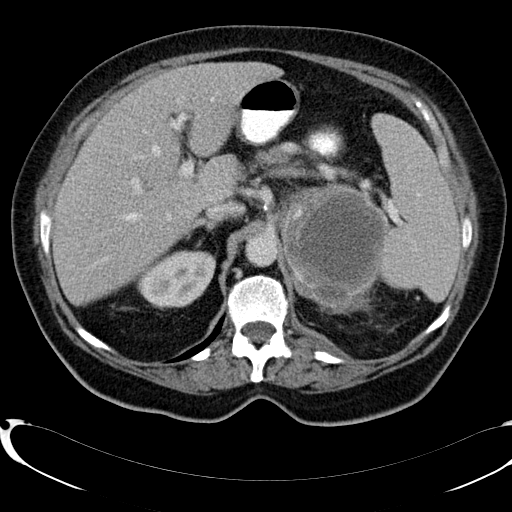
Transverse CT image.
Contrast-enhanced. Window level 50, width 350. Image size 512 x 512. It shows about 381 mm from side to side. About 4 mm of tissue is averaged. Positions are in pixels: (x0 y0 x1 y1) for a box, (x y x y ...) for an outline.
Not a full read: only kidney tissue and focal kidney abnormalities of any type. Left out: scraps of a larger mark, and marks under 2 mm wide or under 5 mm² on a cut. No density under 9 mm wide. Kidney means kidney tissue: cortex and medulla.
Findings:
The right renal parenchyma is at (136 249 218 310); the slice crosses its upper third. No left kidney tissue is outlined on this cut, only the mass.
Mass next to the left kidney, 91 by 77 mm, outline (321 187 346 188 370 200 378 209 386 222 386 237 380 255 378 269 372 283 351 303 342 308 327 307 316 302 306 286 294 273 289 263 284 246 285 226 291 207 300 196 309 191); more likely adrenal than renal; about 30 HU inside.